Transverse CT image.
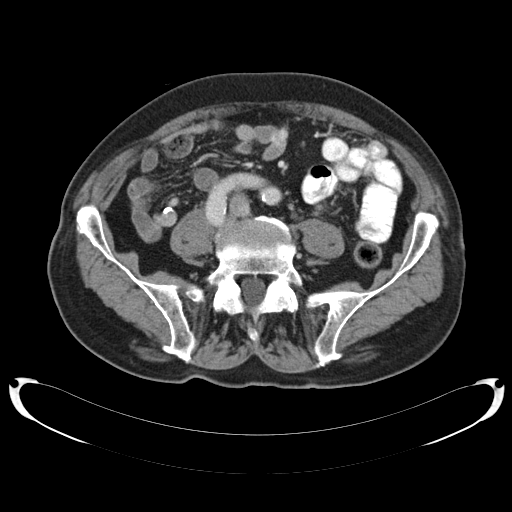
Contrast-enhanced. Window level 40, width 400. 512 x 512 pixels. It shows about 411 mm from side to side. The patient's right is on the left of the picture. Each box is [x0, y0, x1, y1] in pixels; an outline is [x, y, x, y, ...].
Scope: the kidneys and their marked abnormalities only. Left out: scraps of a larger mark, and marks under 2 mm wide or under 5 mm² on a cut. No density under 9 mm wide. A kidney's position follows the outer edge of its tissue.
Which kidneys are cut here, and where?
No kidney is on this slice, which lies about 3 cm below the level of the kidneys.
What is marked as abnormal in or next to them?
None.